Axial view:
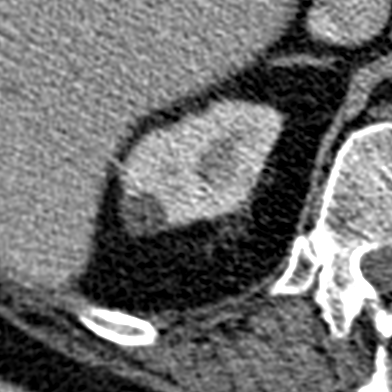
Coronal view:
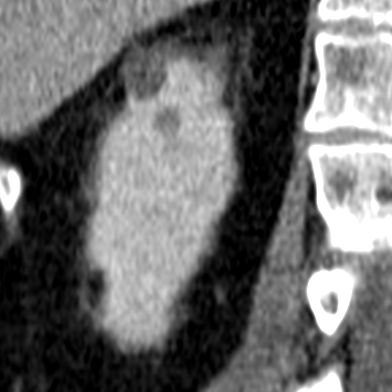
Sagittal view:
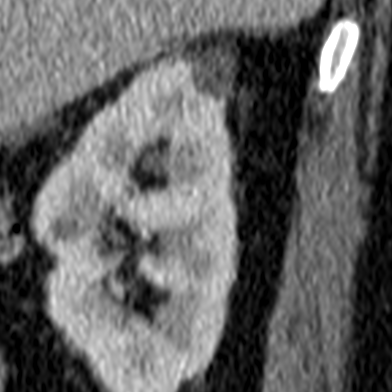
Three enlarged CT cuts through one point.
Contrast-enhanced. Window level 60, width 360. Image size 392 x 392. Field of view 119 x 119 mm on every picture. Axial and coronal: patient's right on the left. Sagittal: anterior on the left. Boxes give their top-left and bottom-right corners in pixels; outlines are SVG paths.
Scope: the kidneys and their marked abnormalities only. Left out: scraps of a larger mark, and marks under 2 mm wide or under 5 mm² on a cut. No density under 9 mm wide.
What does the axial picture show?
Right kidney tissue: outline M223 102H241L243 104H253L257 107H268L279 118L280 123L277 130V138L263 164V172L244 204L226 213L203 215L198 218H192L189 221H181L166 226V210L163 204L147 191L135 194L124 202L120 201V183L123 172L133 157V152L148 137L164 131H170L188 118H193L210 107H215Z; the slice crosses its upper pole.
[{"finding": "abnormality", "kidney": "right", "site": "posterolateral part", "size": "15 by 14 mm", "density": "about 10 HU inside, near water density, lower than the kidney tissue beside it (about 125 HU)", "location": "x1=120 y1=189 x2=168 y2=239"},
{"finding": "abnormality", "kidney": "right", "notes": "only its edge is cut here", "location": "x1=199 y1=165 x2=213 y2=179"}]
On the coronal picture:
Right kidney tissue: outline M166 52H197L204 54L192 67L206 86L215 87L218 90L220 103L225 109L230 131L236 138V165L233 190L228 198L225 212L216 225L212 238L207 243L198 267L177 303L167 335L154 349H126L112 337L109 330L102 323L101 296L106 285L85 256V243L89 238L90 222L93 214V177L101 139L108 132L115 118L122 114L128 101H148L152 97L158 96L162 91L166 82V70L163 62V54Z.
[{"finding": "abnormality", "kidney": "right", "site": "lateral upper pole", "size": "17 by 15 mm", "location": "x1=118 y1=45 x2=168 y2=104"},
{"finding": "abnormality", "kidney": "right", "site": "upper pole", "size": "11 by 9 mm", "location": "x1=148 y1=104 x2=183 y2=134"}]
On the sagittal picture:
Right kidney tissue: outline M197 54L200 56L199 61L192 69L194 84L204 95L223 103L226 131L232 141V177L234 181V204L237 212V261L232 286L227 292L224 303L218 348L215 357L208 363L205 372L199 378L188 380L177 391H108L103 388L95 371L83 356L70 346L52 320L49 308V282L55 263L51 253L43 247L37 237L32 224L31 213L44 186L80 143L88 128L106 107L114 104L136 78L159 64Z.
[{"finding": "abnormality", "kidney": "right", "site": "anterior interpolar region", "size": "8 by 6 mm", "location": "x1=49 y1=219 x2=78 y2=243"},
{"finding": "abnormality", "kidney": "right", "site": "posterior upper pole", "size": "18 by 15 mm", "location": "x1=190 y1=40 x2=240 y2=104"}]
The abnormality at x1=120 y1=189 x2=168 y2=239 (axial), x1=118 y1=45 x2=168 y2=104 (coronal) and x1=190 y1=40 x2=240 y2=104 (sagittal) is one and the same: right kidney, posterolateral upper pole, transverse 14 mm, AP 14 mm, craniocaudal 18 mm.